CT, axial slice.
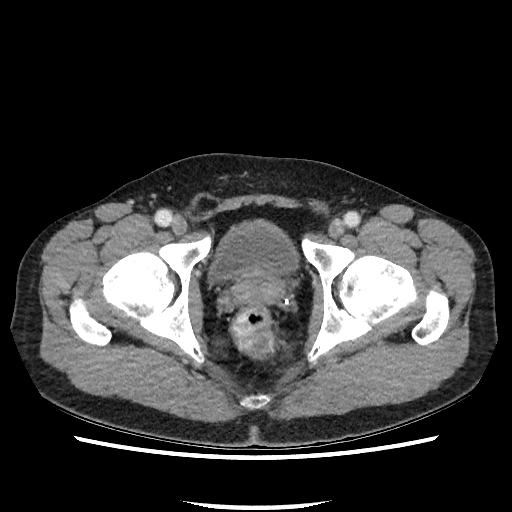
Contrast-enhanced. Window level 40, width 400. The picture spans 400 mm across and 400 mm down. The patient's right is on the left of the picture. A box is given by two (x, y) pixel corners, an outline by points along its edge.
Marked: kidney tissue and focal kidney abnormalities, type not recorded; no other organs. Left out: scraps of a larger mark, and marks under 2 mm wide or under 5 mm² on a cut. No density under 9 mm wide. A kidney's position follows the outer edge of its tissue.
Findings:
This slice is roughly 20 cm below the level of the kidneys and shows no kidney.